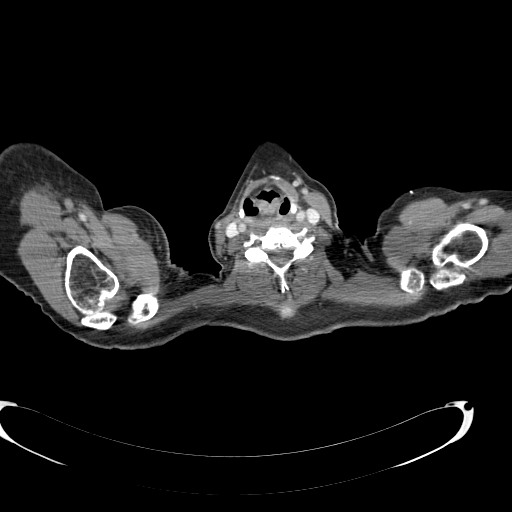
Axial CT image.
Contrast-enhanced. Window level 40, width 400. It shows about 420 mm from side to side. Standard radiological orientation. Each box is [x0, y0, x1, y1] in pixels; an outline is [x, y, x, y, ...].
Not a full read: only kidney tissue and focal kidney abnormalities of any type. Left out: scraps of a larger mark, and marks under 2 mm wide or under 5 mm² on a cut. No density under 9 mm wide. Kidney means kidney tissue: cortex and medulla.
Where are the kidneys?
No kidney is on this slice, which lies roughly 28 cm above the level of the kidneys.
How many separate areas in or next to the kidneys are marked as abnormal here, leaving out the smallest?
None.